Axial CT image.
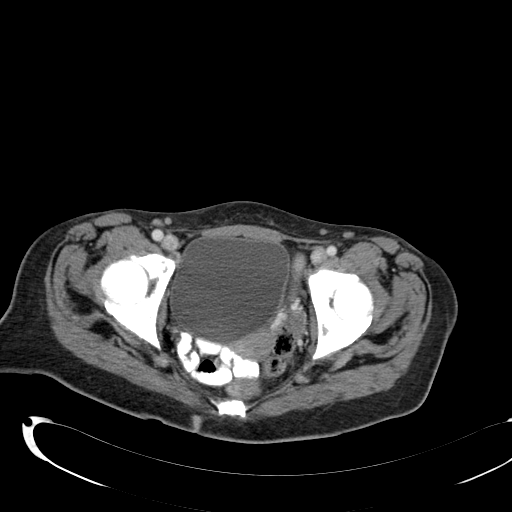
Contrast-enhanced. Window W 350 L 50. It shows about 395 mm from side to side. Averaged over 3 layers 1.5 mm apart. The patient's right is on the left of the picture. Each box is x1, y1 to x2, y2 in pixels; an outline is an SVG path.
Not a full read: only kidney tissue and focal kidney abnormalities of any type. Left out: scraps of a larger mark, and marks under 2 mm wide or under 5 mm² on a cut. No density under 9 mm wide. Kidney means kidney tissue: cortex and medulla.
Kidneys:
No kidney is on this slice, which lies about 13 cm below the level of the kidneys.